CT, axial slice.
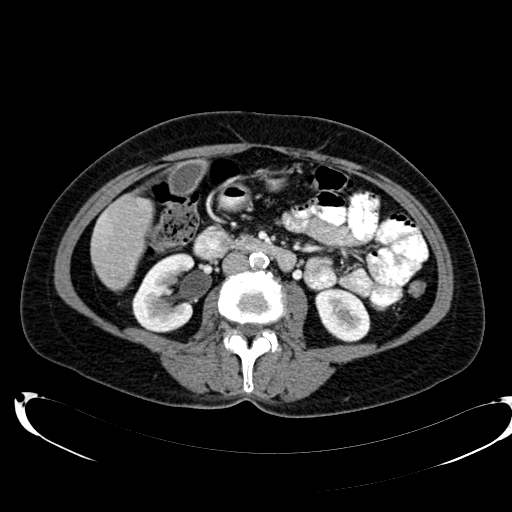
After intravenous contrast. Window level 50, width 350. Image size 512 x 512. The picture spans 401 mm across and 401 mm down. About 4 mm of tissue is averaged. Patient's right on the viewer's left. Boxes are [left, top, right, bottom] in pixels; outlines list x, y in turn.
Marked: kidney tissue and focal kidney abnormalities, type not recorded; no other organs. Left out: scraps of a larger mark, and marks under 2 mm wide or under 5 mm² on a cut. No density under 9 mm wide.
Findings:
Right kidney tissue: outline [175, 255, 190, 256, 193, 260, 193, 267, 185, 270, 180, 276, 175, 278, 167, 285, 160, 294, 160, 298, 162, 304, 166, 309, 174, 308, 183, 302, 188, 303, 192, 308, 191, 318, 183, 325, 172, 331, 162, 332, 148, 330, 145, 327, 146, 326, 141, 321, 139, 322, 139, 320, 134, 315, 133, 302, 136, 294, 143, 284, 150, 270, 158, 263], at the level of its interpolar region. Left kidney tissue: outline [326, 290, 342, 290, 347, 293, 350, 293, 351, 295, 356, 297, 364, 306, 367, 314, 369, 315, 369, 328, 361, 339, 342, 339, 336, 336, 325, 326, 317, 307, 317, 298, 321, 294, 320, 292, 325, 292], at the level of its lower pole.
No lesion is recorded in either kidney on this cut.